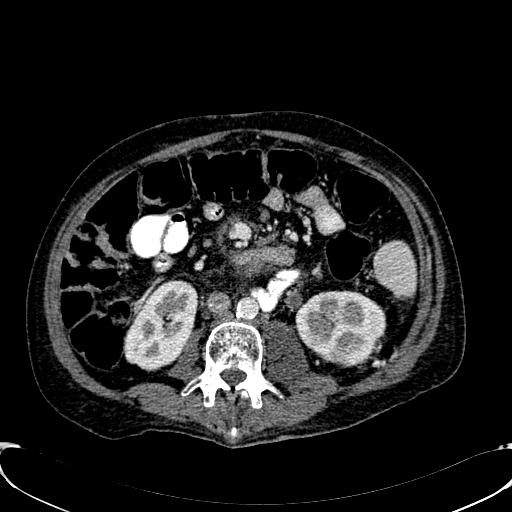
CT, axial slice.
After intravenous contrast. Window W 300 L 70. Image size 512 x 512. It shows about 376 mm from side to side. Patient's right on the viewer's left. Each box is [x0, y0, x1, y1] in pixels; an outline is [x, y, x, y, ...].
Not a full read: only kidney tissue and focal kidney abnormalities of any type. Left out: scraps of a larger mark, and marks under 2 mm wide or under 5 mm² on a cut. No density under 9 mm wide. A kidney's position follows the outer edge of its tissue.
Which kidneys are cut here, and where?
Right kidney [122, 279, 199, 372]; the slice crosses its lower pole. Left kidney [294, 290, 386, 366]; the slice crosses its lower pole.
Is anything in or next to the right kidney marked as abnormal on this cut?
No. The right kidney shows no marked abnormality here.
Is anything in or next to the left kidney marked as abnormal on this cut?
No. No focal abnormality is marked in the left kidney on this image.